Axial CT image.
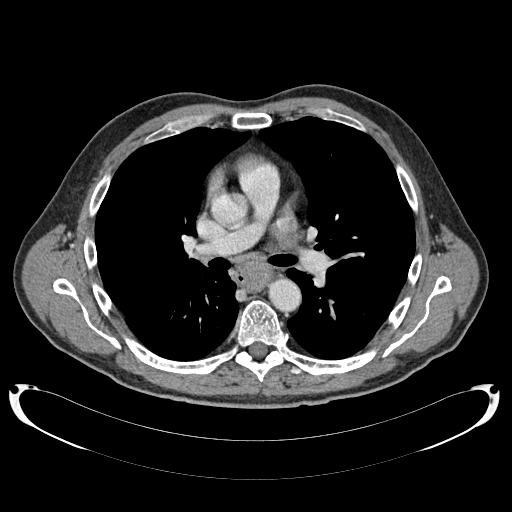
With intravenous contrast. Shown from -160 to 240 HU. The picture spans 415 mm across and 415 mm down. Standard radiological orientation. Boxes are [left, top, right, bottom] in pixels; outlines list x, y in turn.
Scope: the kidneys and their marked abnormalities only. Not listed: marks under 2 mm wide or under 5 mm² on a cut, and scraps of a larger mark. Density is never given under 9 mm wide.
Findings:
This slice is roughly 14 cm above the level of the kidneys and shows no kidney.